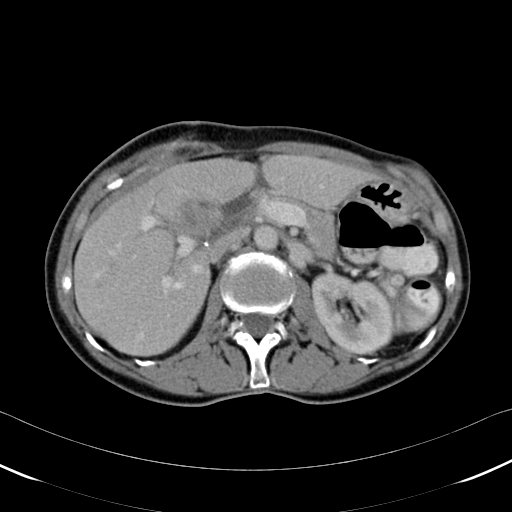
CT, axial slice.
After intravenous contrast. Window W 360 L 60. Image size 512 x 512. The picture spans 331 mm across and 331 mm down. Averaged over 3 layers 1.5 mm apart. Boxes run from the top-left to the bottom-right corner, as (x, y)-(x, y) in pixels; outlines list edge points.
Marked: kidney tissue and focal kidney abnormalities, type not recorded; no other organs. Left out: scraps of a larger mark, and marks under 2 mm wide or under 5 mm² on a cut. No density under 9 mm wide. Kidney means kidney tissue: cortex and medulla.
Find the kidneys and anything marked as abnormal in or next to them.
This cut lies at the very end of the right kidney. Left kidney tissue: (310, 272)-(394, 356).
The left kidney shows no marked focal abnormality here.